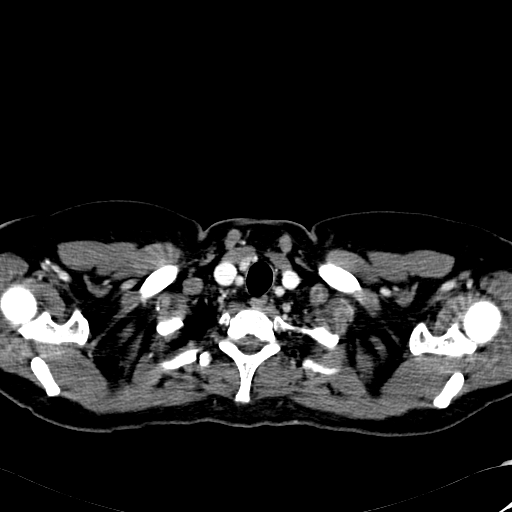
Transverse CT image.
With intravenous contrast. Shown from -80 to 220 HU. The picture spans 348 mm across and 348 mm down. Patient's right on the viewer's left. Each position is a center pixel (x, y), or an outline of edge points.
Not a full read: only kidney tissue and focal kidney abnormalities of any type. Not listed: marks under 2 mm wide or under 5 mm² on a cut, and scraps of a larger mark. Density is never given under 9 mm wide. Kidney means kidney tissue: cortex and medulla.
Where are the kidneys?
The slice lies above the level of the kidneys, by about 25 cm; no kidney tissue is cut.
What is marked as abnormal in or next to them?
None.